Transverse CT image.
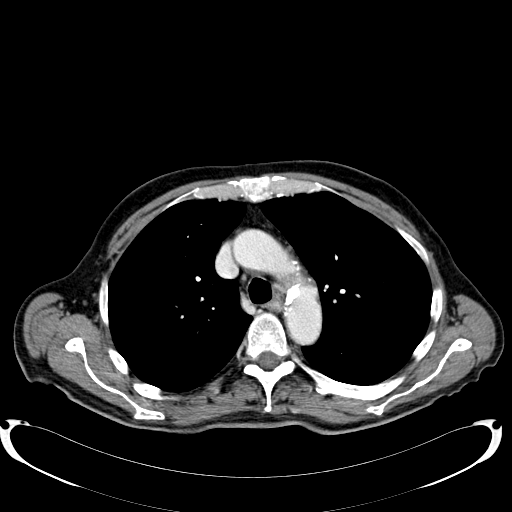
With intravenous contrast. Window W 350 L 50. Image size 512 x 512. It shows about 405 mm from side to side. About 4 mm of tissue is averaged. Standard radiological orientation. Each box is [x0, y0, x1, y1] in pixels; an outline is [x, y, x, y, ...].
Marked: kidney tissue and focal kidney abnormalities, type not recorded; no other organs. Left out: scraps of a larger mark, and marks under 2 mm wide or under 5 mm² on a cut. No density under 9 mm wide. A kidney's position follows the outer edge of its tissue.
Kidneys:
The slice lies above the level of the kidney, by about 21 cm; no kidney tissue is cut.